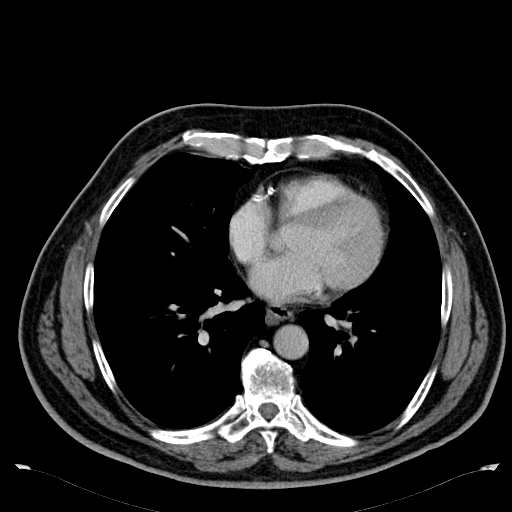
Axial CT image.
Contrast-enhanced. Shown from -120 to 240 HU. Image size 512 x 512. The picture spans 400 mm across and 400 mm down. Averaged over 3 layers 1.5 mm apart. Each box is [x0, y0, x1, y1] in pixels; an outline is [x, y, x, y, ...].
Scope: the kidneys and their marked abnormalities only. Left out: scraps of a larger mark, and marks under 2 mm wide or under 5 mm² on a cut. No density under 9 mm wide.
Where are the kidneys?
No kidney is on this slice, which lies roughly 10 cm above the level of the kidneys.
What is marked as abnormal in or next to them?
None.